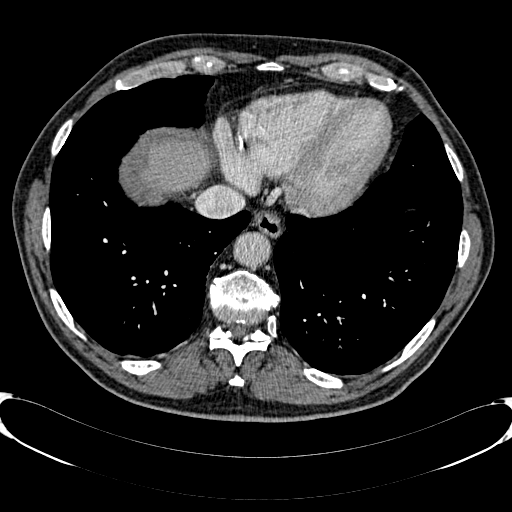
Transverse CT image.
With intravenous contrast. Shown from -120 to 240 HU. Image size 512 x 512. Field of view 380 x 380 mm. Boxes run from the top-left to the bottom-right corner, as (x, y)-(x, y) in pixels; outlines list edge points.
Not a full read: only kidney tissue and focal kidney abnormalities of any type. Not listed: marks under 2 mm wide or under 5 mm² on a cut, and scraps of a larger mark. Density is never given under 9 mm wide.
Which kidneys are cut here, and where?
This slice is about 6 cm above the level of the kidneys and shows no kidney.
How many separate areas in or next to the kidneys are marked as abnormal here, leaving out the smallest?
None.